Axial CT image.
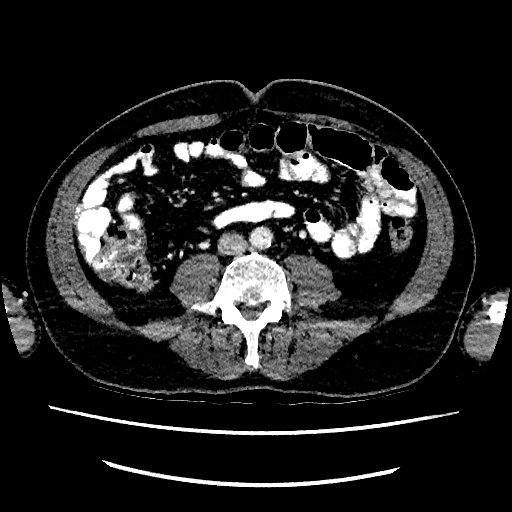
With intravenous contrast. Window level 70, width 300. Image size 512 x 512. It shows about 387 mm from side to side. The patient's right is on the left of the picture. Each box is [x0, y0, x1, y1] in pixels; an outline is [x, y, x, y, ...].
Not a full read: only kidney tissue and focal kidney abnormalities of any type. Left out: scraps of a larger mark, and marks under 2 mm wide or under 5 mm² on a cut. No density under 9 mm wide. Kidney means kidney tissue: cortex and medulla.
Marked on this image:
The slice lies below the level of the kidney, by less than 3 cm; no kidney tissue is cut.